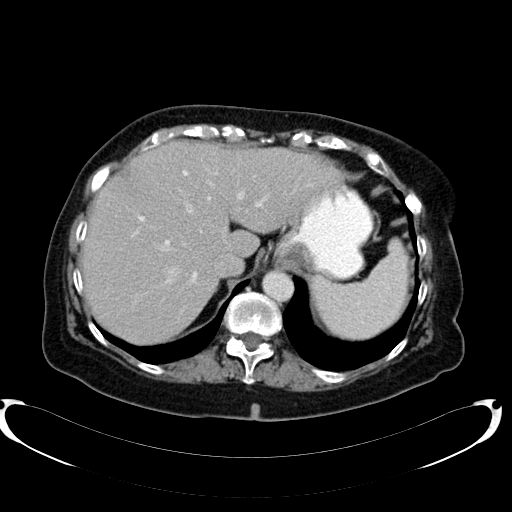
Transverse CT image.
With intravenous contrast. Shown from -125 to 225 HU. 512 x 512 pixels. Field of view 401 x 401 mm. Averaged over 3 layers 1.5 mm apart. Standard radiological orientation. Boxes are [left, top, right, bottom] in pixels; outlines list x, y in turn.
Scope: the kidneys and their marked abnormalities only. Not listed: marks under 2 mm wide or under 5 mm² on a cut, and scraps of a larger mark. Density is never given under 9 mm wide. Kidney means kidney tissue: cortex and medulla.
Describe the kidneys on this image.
No kidney is on this slice, which lies less than 3 cm above the level of the kidneys.